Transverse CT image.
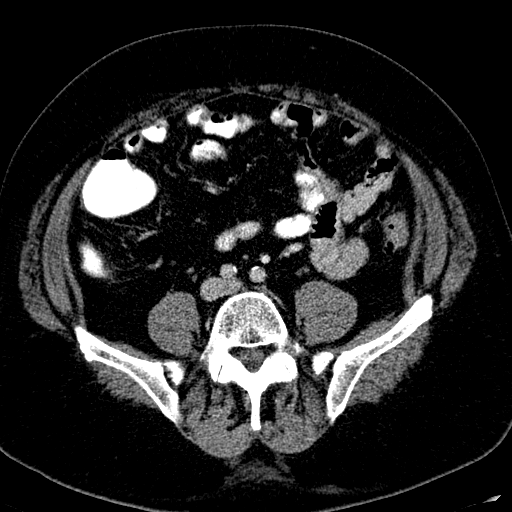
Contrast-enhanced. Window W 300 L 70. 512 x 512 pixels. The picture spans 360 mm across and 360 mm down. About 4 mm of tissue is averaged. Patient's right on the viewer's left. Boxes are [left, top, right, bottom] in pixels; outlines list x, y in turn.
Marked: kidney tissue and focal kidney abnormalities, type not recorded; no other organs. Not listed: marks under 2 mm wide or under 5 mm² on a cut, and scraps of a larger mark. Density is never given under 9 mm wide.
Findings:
No kidney is on this slice, which lies roughly 4 cm below the level of the kidneys.